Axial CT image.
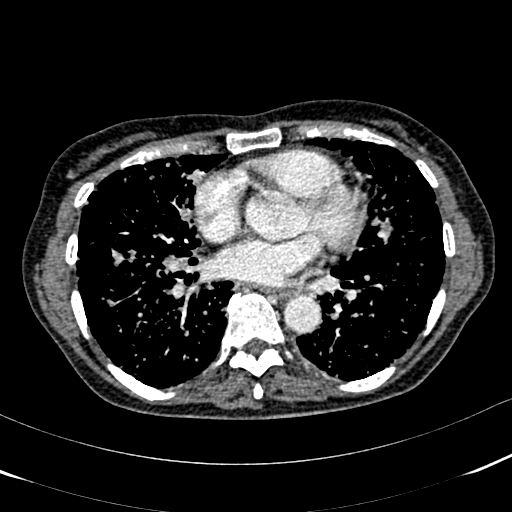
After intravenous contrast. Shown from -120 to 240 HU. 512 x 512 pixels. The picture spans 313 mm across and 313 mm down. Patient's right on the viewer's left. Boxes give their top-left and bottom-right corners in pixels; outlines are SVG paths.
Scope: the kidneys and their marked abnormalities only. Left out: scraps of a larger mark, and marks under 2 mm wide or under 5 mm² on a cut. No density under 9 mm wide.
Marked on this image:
The slice lies above the level of the kidneys, by roughly 8 cm; no kidney tissue is cut.